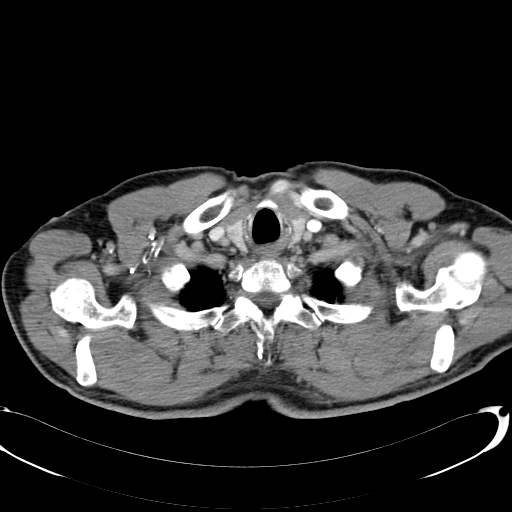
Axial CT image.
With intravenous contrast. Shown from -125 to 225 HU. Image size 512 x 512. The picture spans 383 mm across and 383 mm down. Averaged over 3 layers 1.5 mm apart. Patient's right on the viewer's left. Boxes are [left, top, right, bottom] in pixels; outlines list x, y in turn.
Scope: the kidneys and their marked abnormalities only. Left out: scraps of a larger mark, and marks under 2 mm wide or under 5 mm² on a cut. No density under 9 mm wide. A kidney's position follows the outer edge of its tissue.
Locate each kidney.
The slice lies above the level of the kidneys, by about 30 cm; no kidney tissue is cut.
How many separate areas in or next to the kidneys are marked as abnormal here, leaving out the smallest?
None.